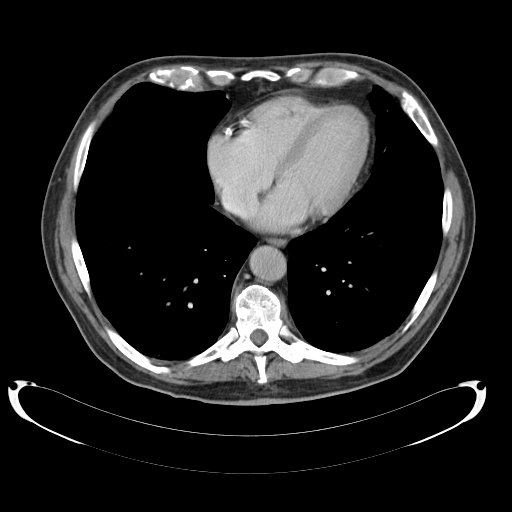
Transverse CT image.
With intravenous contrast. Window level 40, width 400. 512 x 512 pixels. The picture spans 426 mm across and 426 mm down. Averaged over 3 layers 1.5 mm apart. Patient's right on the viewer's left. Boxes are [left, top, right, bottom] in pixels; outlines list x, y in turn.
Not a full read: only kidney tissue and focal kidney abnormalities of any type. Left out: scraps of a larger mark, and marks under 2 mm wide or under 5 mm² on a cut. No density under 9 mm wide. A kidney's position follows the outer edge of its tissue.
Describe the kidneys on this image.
This slice is about 7 cm above the level of the kidneys and shows no kidney.